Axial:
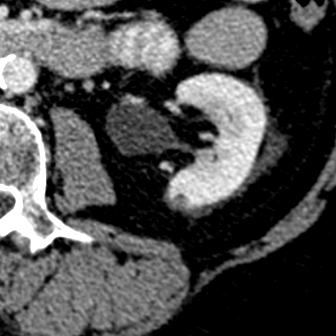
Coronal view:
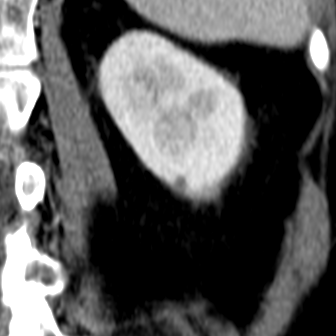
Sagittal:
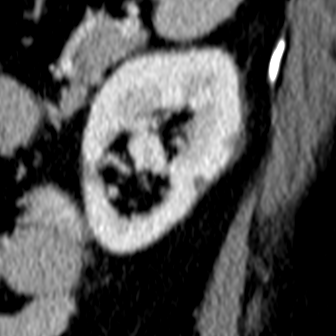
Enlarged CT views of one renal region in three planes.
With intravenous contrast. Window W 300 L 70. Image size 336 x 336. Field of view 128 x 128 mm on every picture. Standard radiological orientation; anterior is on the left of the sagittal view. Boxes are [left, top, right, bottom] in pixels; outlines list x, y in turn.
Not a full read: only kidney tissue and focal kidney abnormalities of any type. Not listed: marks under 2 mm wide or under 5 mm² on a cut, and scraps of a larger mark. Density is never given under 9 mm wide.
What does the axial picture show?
Left kidney [165, 70, 269, 217].
- 6 x 6 mm focal abnormality of the left kidney, posteromedial part, at [171, 193, 190, 212].
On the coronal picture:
Left kidney tissue: [97, 27, 247, 199].
5 x 4 mm focal abnormality of the left kidney, at [172, 174, 188, 192].
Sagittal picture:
Left kidney tissue: outline [188, 49, 222, 50, 233, 60, 241, 75, 247, 108, 247, 128, 242, 133, 236, 133, 231, 140, 231, 148, 235, 155, 234, 164, 212, 184, 208, 184, 200, 177, 198, 177, 195, 181, 197, 188, 196, 197, 187, 212, 159, 238, 149, 245, 140, 248, 134, 253, 114, 254, 101, 246, 99, 243, 85, 210, 83, 137, 93, 105, 100, 91, 106, 86, 107, 82, 115, 73, 119, 71, 123, 65, 125, 65, 131, 59, 154, 53, 167, 53, 171, 51].
- 6 x 5 mm focal abnormality of the left kidney, posterior interpolar region, at [193, 174, 211, 193].
- Focal abnormality of the left kidney, outline [237, 132, 245, 133, 247, 138, 247, 144, 244, 150, 244, 153, 240, 155, 232, 154, 230, 147, 231, 137, 233, 134]; seen only at its margin on this cut.
The focal abnormality at [171, 193, 190, 212] (axial), [172, 174, 188, 192] (coronal) and [193, 174, 211, 193] (sagittal) is one and the same: left kidney, posteromedial interpolar region, 6 x 6 x 6 mm (transverse x AP x craniocaudal).